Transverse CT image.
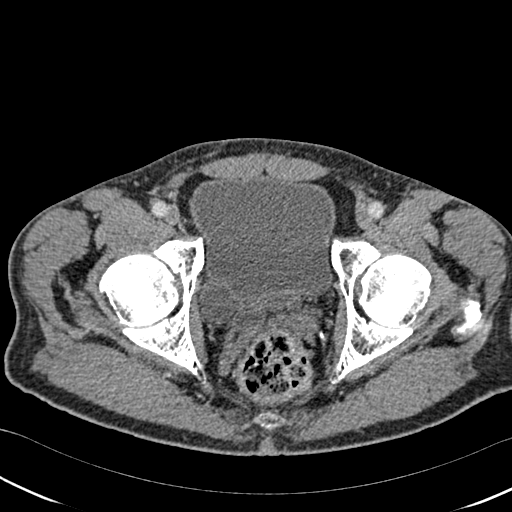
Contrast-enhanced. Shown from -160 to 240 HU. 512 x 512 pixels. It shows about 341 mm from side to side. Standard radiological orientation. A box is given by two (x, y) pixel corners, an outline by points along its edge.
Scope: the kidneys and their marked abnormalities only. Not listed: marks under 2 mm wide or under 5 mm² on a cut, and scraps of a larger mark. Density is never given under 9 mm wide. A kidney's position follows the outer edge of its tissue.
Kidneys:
This slice is about 18 cm below the level of the kidneys and shows no kidney.